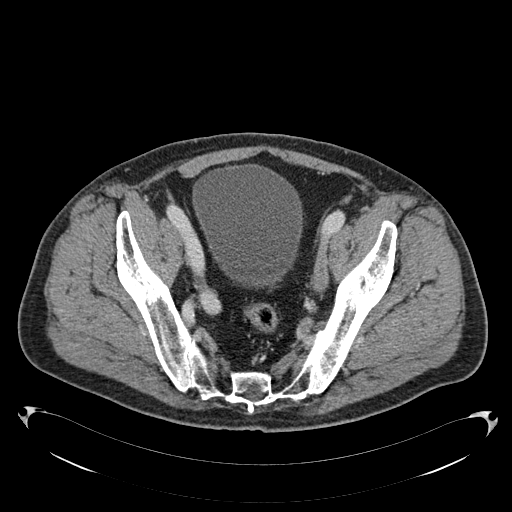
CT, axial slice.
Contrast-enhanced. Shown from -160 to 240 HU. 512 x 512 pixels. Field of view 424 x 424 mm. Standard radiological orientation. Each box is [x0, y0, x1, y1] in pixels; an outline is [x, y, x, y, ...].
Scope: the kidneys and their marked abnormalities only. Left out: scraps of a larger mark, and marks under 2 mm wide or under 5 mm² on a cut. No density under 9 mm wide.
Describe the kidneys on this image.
No kidney is on this slice, which lies about 12 cm below the level of the kidney.